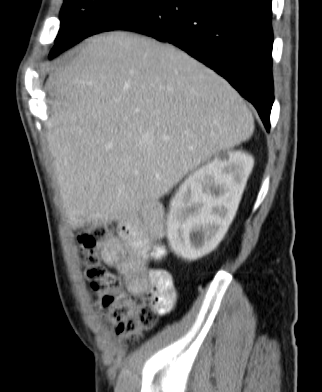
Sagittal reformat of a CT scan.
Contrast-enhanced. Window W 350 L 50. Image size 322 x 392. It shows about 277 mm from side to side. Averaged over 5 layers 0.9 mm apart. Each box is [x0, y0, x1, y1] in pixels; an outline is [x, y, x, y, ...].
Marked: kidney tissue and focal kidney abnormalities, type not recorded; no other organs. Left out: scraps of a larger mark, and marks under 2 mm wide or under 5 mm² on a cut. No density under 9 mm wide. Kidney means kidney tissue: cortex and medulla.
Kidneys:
Right kidney tissue: outline [236, 150, 241, 150, 250, 154, 253, 157, 253, 166, 251, 168, 250, 175, 246, 187, 241, 196, 241, 200, 236, 213, 225, 236, 213, 251, 203, 257, 189, 261, 177, 256, 171, 249, 166, 236, 169, 205, 172, 196, 185, 178, 201, 166, 214, 158, 217, 158, 220, 162, 226, 162, 229, 159, 229, 152].
[{"finding": "focal lesion", "kidney": "right", "site": "lower third", "size": "16 mm", "density": "average density 20 HU, darker than the nearby kidney tissue (about 120 HU)", "location": "[189, 229, 204, 249]"},
{"finding": "focal lesion", "kidney": "right", "site": "upper third", "size": "12 mm", "density": "average density 40 HU, lower than the kidney tissue beside it (about 120 HU)", "location": "[215, 150, 231, 163]"}]